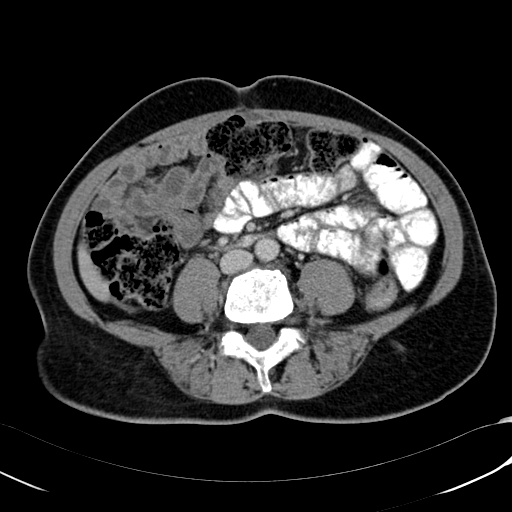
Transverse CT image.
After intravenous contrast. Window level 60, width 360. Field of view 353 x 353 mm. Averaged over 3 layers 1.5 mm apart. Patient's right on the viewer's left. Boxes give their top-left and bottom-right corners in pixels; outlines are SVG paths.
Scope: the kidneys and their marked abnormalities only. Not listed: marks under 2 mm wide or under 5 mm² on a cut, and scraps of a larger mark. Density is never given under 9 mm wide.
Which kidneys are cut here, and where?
No kidney is on this slice, which lies less than 3 cm below the level of the kidneys.
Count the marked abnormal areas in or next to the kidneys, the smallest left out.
None.